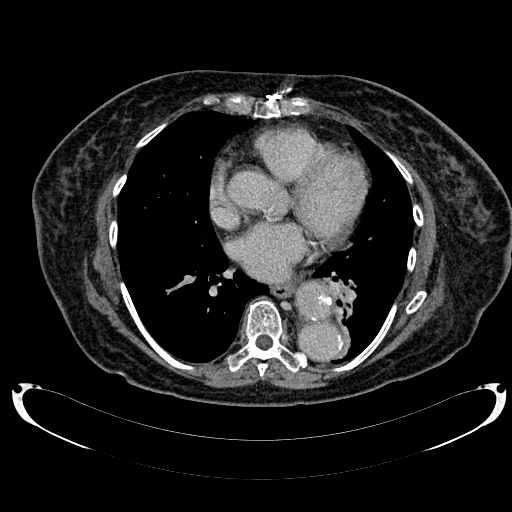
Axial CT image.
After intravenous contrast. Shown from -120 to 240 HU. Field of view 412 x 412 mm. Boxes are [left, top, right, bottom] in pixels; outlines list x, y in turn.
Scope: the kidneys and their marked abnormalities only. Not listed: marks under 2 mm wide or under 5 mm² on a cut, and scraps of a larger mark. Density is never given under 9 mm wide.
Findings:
This slice is roughly 11 cm above the level of the kidneys and shows no kidney.